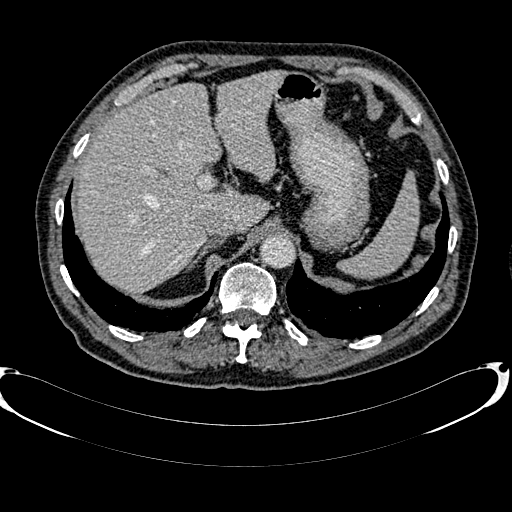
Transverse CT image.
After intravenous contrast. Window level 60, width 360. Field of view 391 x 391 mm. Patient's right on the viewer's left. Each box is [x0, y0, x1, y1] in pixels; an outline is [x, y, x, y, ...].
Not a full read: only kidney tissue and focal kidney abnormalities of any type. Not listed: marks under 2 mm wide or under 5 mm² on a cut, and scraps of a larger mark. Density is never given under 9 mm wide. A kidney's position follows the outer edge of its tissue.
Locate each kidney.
This slice is less than 3 cm above the level of the kidneys and shows no kidney.
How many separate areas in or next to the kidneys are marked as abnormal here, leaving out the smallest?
None.